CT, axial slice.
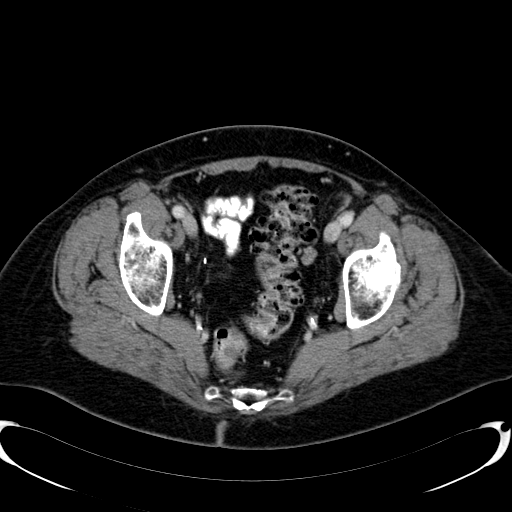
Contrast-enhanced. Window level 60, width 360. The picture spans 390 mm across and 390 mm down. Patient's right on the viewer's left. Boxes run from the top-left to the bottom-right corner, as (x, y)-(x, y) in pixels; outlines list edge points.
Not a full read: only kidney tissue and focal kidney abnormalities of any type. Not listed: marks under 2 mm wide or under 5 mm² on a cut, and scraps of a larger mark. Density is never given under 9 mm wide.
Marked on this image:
No kidney is on this slice, which lies about 13 cm below the level of the kidney.